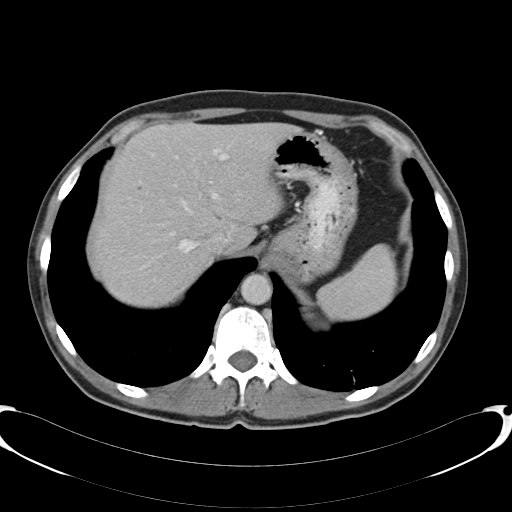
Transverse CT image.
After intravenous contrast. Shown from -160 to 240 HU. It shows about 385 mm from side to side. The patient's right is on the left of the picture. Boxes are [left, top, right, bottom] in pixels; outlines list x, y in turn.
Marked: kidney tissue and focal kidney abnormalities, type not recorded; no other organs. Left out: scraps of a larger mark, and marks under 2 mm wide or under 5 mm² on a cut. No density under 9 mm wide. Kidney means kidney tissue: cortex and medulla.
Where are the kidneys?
This slice is roughly 3 cm above the level of the kidneys and shows no kidney.
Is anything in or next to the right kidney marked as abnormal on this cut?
No.
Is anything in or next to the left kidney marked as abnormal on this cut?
No.